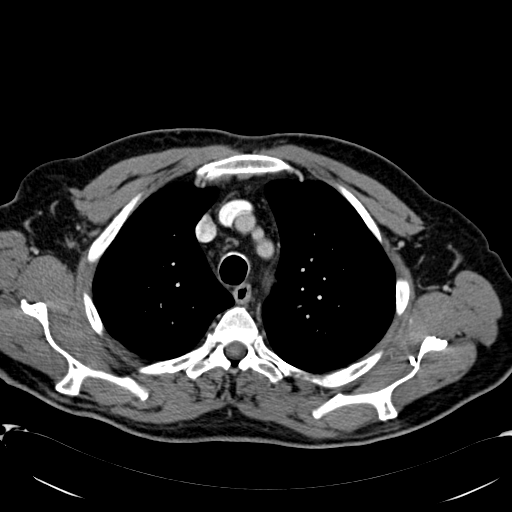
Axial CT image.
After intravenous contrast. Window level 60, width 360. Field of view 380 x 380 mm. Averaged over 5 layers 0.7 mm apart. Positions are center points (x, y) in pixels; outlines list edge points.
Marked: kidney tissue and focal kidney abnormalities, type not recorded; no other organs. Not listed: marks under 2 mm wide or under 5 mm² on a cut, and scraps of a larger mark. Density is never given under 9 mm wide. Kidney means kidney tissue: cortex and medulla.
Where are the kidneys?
No kidney is on this slice, which lies about 23 cm above the level of the kidney.
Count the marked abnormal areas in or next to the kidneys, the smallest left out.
None.